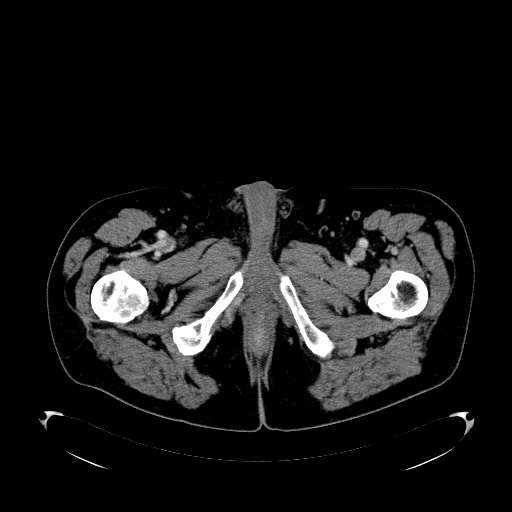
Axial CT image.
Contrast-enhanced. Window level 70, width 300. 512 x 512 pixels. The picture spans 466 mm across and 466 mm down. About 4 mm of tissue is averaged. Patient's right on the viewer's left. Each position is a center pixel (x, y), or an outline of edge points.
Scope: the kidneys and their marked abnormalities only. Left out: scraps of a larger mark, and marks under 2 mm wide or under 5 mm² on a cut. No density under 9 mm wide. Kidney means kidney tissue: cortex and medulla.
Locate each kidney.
This slice is about 27 cm below the level of the kidneys and shows no kidney.
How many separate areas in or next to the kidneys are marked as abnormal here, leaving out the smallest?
None.